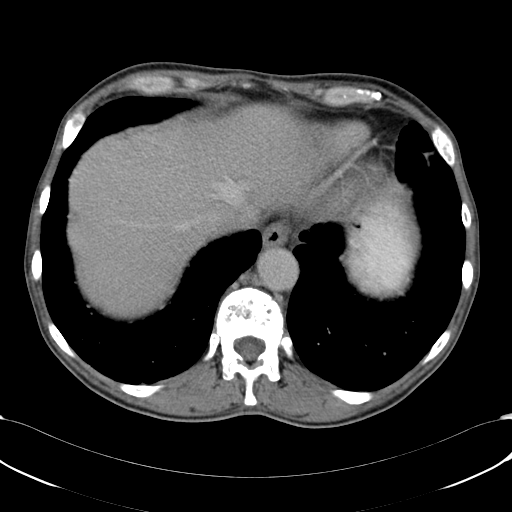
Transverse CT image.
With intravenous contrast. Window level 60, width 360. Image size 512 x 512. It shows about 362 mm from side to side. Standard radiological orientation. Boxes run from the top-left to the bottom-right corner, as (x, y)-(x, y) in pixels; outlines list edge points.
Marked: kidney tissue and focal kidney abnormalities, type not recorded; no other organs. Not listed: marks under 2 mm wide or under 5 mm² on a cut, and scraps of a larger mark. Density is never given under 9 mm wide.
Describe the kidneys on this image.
The slice lies above the level of the kidneys, by roughly 3 cm; no kidney tissue is cut.